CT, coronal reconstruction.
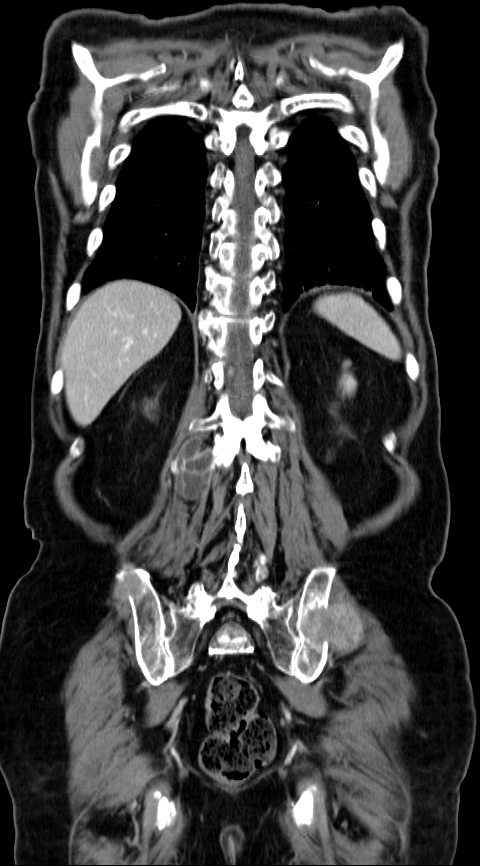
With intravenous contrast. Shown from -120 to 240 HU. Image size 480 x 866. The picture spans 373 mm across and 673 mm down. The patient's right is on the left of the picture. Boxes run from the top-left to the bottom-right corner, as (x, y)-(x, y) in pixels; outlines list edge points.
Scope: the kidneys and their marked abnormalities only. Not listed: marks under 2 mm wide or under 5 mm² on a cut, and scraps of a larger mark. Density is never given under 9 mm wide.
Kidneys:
The right kidney is not seen on this cut. Left kidney (340, 361)-(358, 395).